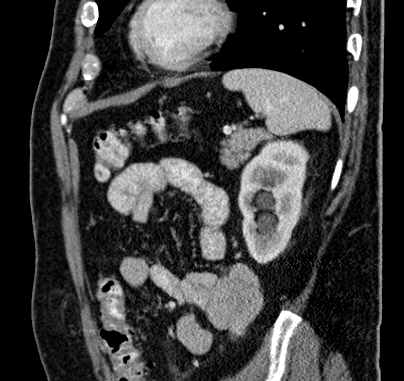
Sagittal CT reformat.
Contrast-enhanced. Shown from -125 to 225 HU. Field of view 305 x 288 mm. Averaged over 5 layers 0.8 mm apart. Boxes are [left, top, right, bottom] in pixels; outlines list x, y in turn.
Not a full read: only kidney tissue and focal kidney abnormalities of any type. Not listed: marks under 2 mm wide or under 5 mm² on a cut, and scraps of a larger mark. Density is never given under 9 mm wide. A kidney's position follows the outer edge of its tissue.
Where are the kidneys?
Left kidney tissue: outline [279, 141, 292, 141, 298, 143, 305, 149, 308, 155, 302, 191, 302, 208, 300, 218, 292, 232, 287, 247, 271, 262, 260, 265, 252, 258, 243, 234, 243, 217, 239, 208, 241, 179, 247, 165, 261, 149, 269, 143].
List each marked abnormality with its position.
No focal abnormality is marked in the left kidney on this image.